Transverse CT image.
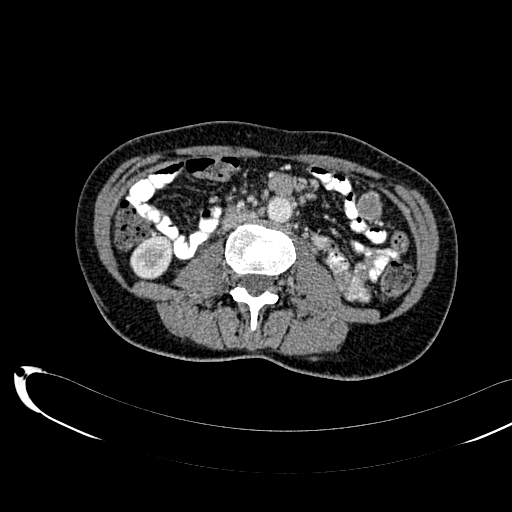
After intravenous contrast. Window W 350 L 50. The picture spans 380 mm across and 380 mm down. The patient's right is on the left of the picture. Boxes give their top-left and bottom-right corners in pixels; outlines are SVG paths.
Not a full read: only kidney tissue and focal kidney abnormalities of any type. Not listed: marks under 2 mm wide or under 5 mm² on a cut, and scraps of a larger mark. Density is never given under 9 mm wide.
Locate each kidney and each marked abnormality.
Right kidney tissue: outline M155 236L164 237V239L170 242V263L168 264L166 271L158 278H140L132 267L133 252L144 241L149 240L150 238Z, at the level of its lower pole. The left kidney is not seen on this cut.
The right kidney shows no marked abnormality here.